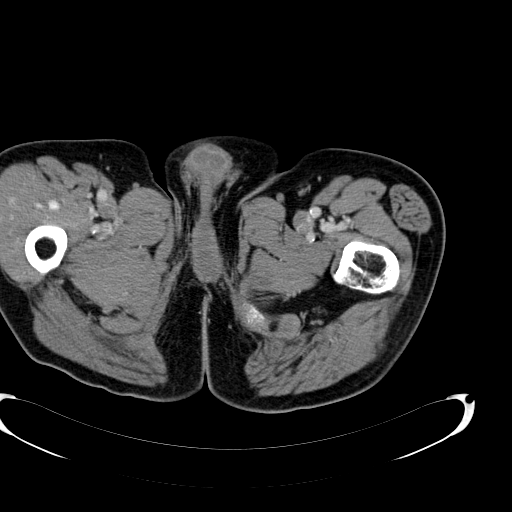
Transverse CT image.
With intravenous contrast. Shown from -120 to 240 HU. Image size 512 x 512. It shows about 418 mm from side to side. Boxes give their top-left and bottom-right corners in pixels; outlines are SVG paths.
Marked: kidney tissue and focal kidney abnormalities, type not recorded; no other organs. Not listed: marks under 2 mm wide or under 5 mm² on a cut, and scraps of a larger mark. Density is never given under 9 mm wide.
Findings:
This slice is about 22 cm below the level of the kidneys and shows no kidney.